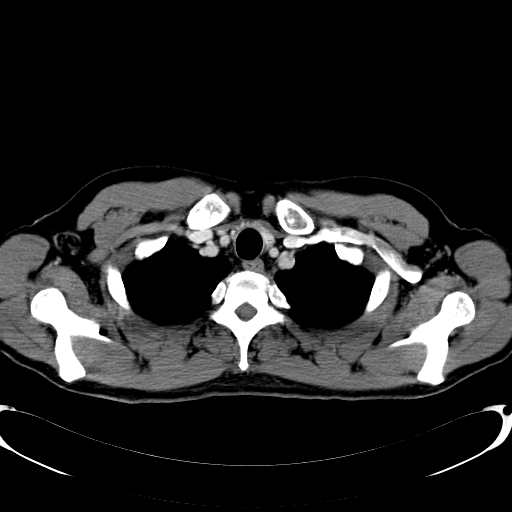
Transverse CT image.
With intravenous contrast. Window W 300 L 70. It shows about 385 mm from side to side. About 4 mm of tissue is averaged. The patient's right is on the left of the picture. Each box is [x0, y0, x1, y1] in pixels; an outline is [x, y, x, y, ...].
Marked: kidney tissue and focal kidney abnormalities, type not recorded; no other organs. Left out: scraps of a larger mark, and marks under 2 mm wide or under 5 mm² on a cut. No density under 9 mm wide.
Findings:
This slice is about 29 cm above the level of the kidneys and shows no kidney.